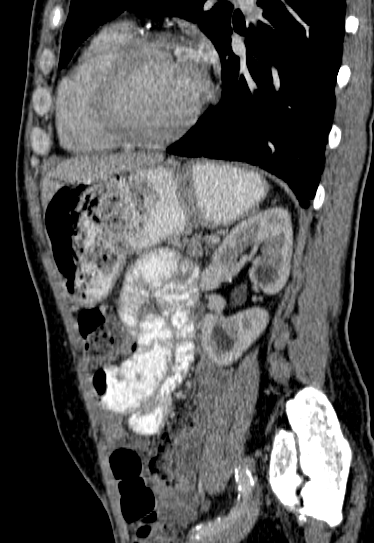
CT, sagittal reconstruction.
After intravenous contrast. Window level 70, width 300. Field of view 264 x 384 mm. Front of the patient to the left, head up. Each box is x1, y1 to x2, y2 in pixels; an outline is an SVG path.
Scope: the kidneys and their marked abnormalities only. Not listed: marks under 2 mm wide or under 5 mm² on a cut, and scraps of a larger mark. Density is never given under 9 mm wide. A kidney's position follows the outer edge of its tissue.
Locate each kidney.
Left kidney tissue: in two parts, outline M266 208H286L289 211V215L291 217L294 242L289 269L290 275L286 280L287 281L284 289L280 293H276L274 295H268L265 293L257 283L263 282L265 284L267 282H270L276 271L268 265H266L264 267L261 265L256 271L258 281L254 282L250 279L248 274L253 266V263L251 261H249L240 271L235 272L234 277L231 280H226L223 282L221 286H218L209 291H204L201 289L200 278L202 272L211 262L213 251L226 236L242 221L258 212H264Z and outline M250 308H268L270 322L262 330L261 333L253 340L245 352L234 363L231 365H220L213 361L208 356V353L203 344L201 329V321L204 317L203 315L211 310H220L217 313L220 316H232L238 312H242Z.
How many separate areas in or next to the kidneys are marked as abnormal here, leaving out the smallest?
Two.
- Focal lesion of the left kidney, lower pole, 19 by 12 mm, at x1=212 y1=324 x2=235 y2=351; average density 5 HU, near water density.
- 15 by 14 mm focal lesion of the left kidney, posterior part, at x1=255 y1=264 x2=277 y2=285; mean about 10 HU, near water density, lower than the kidney tissue beside it (about 80 HU).